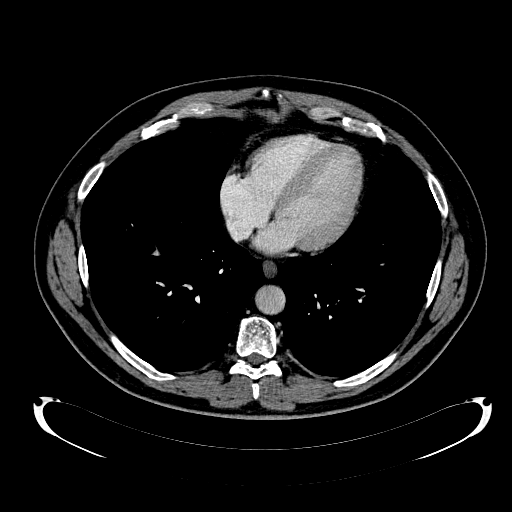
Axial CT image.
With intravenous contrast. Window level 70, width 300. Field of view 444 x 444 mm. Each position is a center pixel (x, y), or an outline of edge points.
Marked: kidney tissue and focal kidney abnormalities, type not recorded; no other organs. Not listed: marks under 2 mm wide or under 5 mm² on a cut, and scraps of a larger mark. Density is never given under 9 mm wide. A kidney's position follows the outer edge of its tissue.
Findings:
This slice is about 10 cm above the level of the kidneys and shows no kidney.